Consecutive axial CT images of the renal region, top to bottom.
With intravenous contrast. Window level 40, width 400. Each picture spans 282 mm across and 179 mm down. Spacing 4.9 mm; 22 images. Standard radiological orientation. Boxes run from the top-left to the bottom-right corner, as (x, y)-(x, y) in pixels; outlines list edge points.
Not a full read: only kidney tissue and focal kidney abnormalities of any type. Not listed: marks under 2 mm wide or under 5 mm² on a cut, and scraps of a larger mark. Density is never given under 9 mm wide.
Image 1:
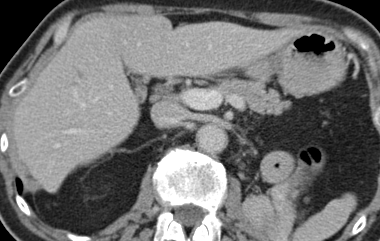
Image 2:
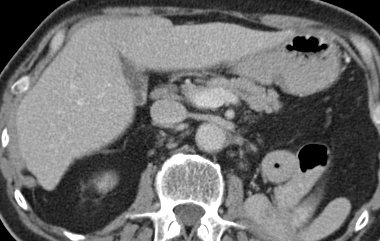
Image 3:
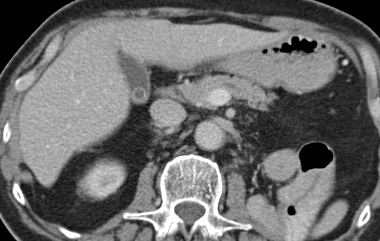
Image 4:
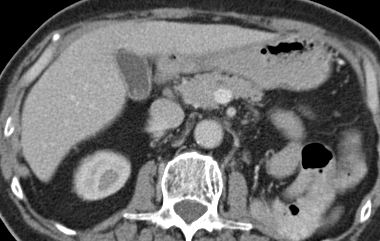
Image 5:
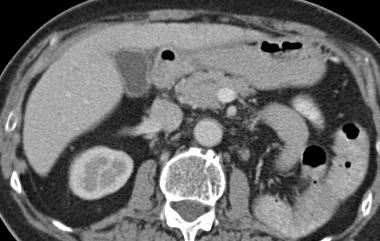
The right kidney comes into view on image 2. Image 5: right kidney (68, 145)-(135, 202). No abnormality is marked on images 1 to 5.
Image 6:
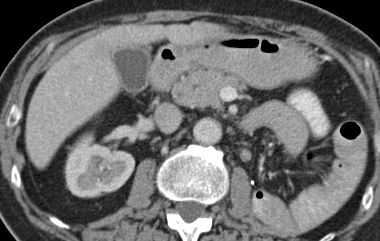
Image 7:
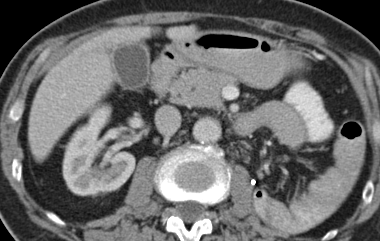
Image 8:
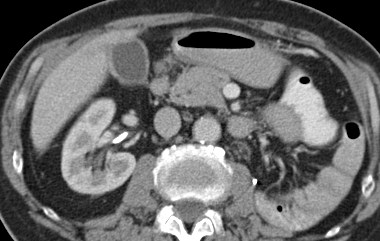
Image 8: right kidney (60, 96)-(138, 197). No abnormality is marked on images 6 to 8.
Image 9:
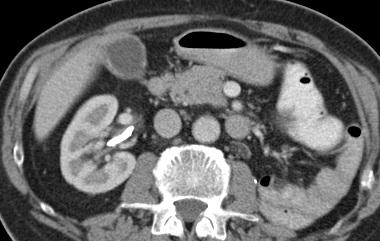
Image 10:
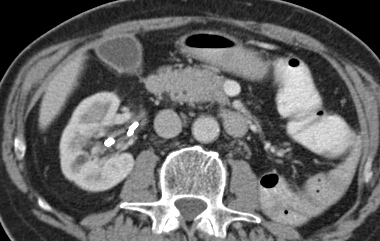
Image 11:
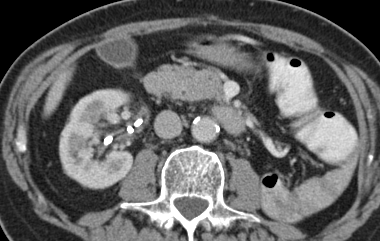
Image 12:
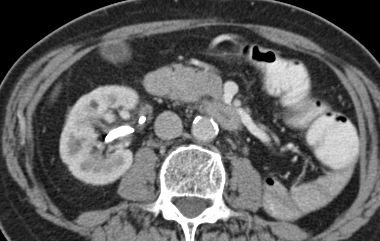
On image 9, right kidney (58, 94)-(138, 195). 9 x 8 mm abnormality of the right kidney, posterolateral part, at the junction of the interpolar region and upper pole, seen from image 10 to 11; on image 10 it is at (75, 153)-(89, 165). Abnormality of the right kidney, seen on image 11, (59, 134)-(65, 139); under 5 mm on this cut. 7 x 6 mm abnormality of the right kidney, anterior part, at the junction of the lower pole and interpolar region, on image 12 at (89, 99)-(100, 110).
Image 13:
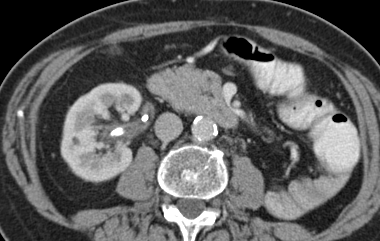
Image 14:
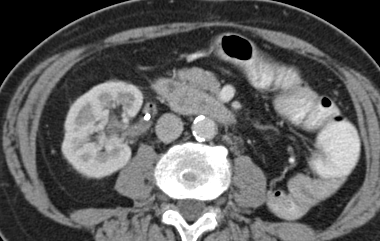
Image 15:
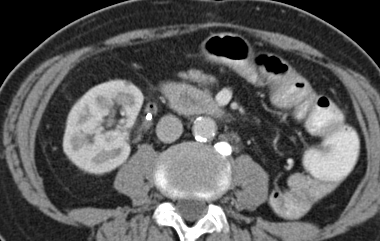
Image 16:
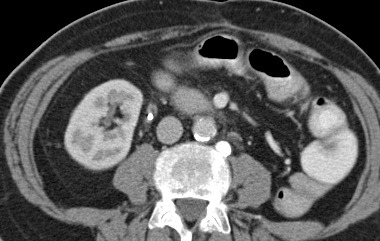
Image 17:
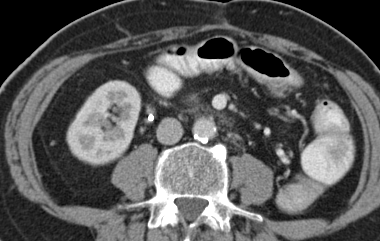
On image 17, right kidney (65, 79)-(143, 166). 7 x 5 mm abnormality of the right kidney, lateral interpolar region, seen on image 13, (71, 135)-(81, 146). The right kidney has an abnormality of 5 x 4 mm, anteromedial lower pole, seen on image 15, (123, 79)-(132, 87).
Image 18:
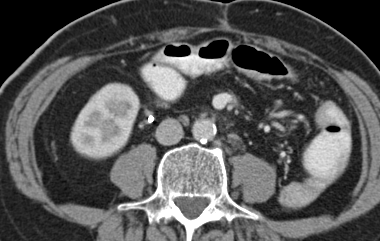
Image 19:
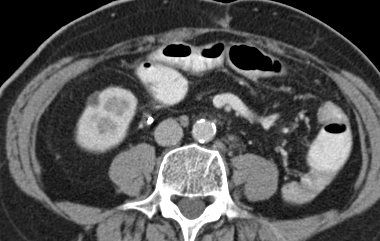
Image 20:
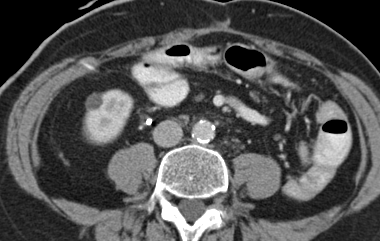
On image 20, right kidney outline (110, 90) (120, 90) (121, 92) (128, 94) (132, 98) (133, 108) (130, 111) (128, 119) (126, 120) (121, 132) (113, 140) (106, 144) (95, 144) (92, 141) (90, 141) (86, 136) (84, 131) (84, 120) (86, 118) (87, 112) (98, 109) (101, 106) (103, 103) (104, 94) (109, 92). An abnormality on the right continues beyond image 20.
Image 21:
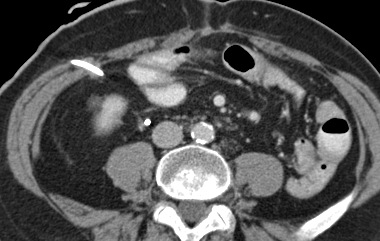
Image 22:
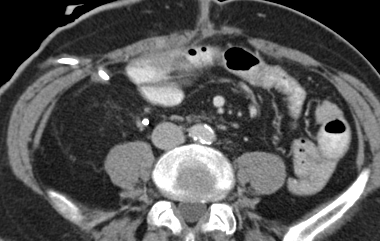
Abnormality of the right kidney, anterolateral lower pole, 18 x 13 mm, on images 19 to 21, widest on image 20 at (83, 90)-(105, 113); attenuation near 10 HU, near water density. Right kidney: last seen on image 21.
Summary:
Right kidney: about 12 cm long, about 170 mL of kidney tissue, six marked abnormalities seen on these images.
There is no left kidney.